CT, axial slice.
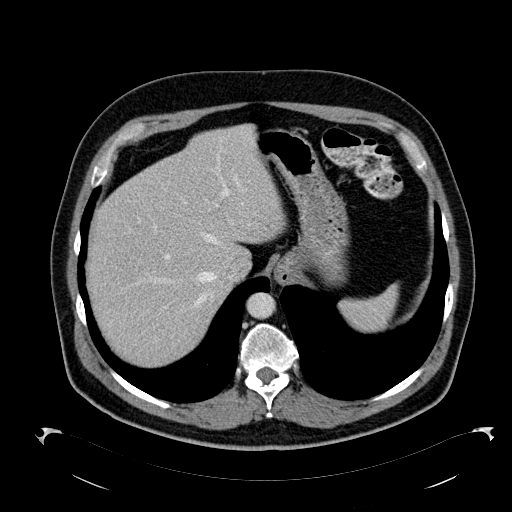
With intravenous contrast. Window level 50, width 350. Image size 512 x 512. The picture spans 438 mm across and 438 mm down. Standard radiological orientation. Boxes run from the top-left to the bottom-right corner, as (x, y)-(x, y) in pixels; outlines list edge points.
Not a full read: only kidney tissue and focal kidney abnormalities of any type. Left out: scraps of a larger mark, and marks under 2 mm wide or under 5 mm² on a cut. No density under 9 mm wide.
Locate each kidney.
This slice is about 4 cm above the level of the kidneys and shows no kidney.
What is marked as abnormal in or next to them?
None.